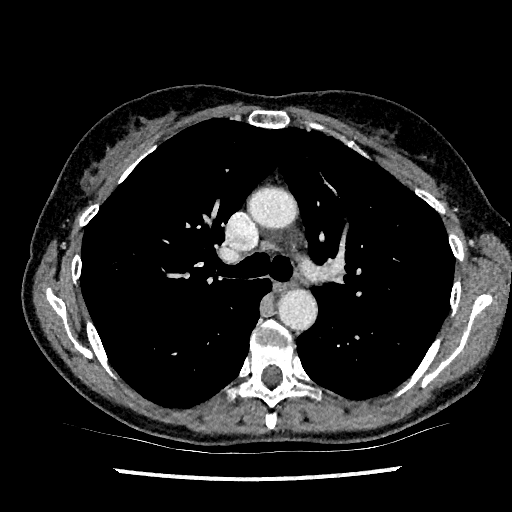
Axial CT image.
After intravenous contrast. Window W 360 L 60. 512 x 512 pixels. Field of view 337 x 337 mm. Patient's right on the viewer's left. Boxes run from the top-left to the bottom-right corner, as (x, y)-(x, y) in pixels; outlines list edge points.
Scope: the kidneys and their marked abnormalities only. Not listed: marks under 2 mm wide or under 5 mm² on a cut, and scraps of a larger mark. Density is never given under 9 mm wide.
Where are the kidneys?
This slice is about 17 cm above the level of the kidneys and shows no kidney.
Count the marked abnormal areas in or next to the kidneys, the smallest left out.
None.